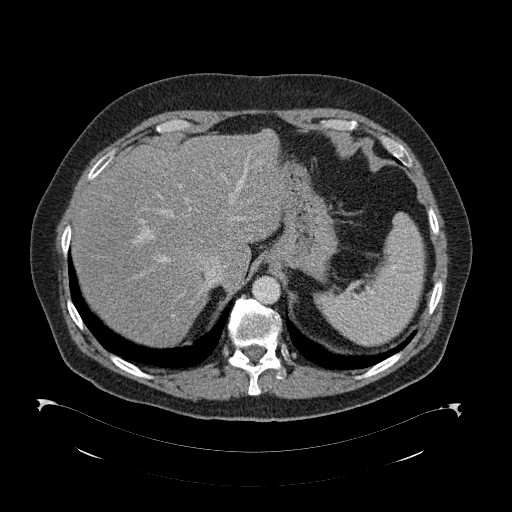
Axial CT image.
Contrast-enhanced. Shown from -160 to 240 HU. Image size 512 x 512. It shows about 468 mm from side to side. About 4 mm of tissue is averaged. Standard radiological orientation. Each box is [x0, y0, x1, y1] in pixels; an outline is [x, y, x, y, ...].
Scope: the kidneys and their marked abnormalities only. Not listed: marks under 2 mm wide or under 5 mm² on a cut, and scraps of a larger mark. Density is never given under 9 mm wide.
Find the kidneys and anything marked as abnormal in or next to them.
No kidney is on this slice, which lies about 3 cm above the level of the kidneys.